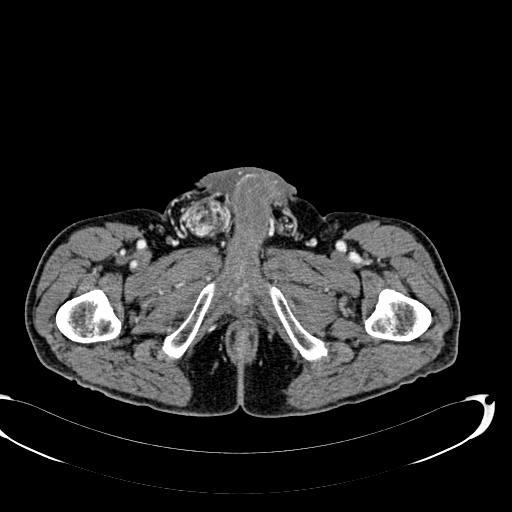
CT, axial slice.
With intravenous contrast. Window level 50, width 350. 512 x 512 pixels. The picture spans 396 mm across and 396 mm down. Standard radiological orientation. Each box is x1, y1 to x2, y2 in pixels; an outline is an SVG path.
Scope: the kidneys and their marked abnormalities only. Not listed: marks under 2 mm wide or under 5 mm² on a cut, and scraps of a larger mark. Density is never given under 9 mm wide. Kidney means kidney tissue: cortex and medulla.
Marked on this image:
The slice lies below the level of the kidney, by roughly 22 cm; no kidney tissue is cut.